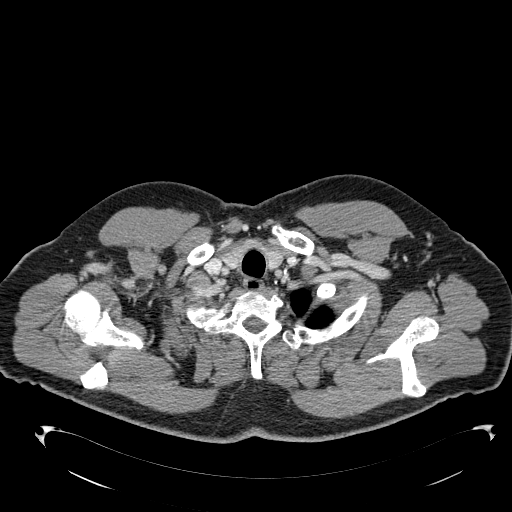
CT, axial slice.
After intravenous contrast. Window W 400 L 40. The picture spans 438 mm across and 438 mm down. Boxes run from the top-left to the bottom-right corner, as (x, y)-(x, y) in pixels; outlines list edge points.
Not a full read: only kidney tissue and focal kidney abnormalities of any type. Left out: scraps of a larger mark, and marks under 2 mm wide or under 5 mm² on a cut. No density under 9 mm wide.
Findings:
No kidney is on this slice, which lies about 27 cm above the level of the kidneys.